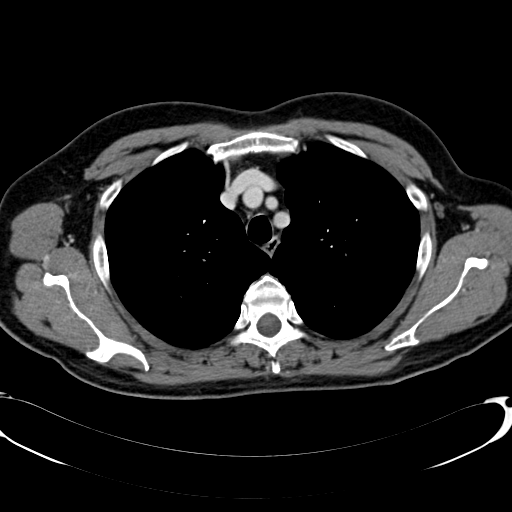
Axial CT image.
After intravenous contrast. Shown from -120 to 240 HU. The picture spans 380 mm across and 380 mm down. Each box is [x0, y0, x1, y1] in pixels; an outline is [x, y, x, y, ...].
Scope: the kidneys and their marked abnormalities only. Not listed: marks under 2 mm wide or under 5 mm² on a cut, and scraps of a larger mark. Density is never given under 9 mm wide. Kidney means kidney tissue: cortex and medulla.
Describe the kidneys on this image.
This slice is about 19 cm above the level of the kidneys and shows no kidney.